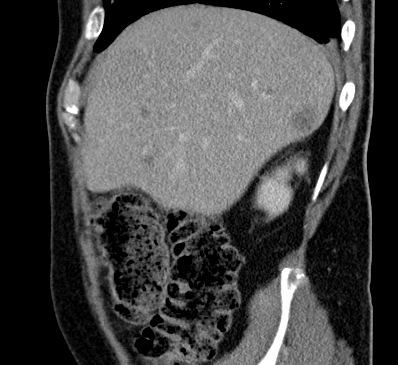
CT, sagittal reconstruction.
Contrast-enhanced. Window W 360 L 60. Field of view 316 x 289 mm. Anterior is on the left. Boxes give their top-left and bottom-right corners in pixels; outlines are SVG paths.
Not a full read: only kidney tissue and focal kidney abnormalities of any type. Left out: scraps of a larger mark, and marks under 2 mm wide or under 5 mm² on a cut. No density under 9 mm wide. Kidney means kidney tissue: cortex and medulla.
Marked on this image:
Right kidney tissue: outline M292 159H304L307 162L305 166H299L298 172L293 174L286 181L293 191L291 204L281 214L277 216H268L263 210L254 205L256 200V189L258 185L272 172V170L276 167L286 164Z.
- 6 x 4 mm lesion of the right kidney, posterior part, at x1=297 y1=164 x2=305 y2=172.